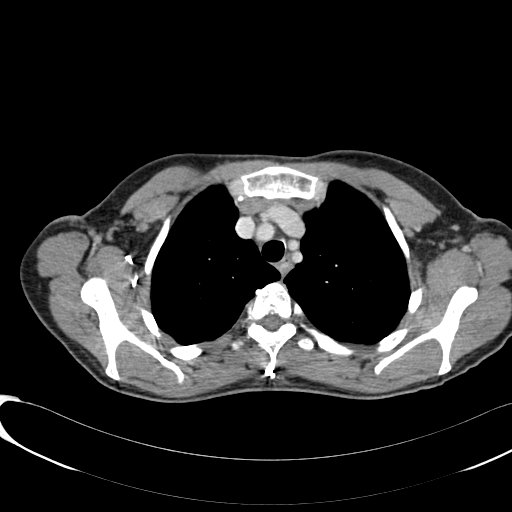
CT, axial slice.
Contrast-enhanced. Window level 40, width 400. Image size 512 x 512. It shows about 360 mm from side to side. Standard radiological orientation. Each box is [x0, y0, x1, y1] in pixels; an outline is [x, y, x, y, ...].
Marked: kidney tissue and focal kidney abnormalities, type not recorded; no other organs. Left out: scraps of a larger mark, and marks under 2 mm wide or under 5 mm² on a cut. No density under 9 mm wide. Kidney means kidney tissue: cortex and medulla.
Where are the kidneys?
The slice lies above the level of the kidneys, by about 21 cm; no kidney tissue is cut.
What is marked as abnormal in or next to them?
None.